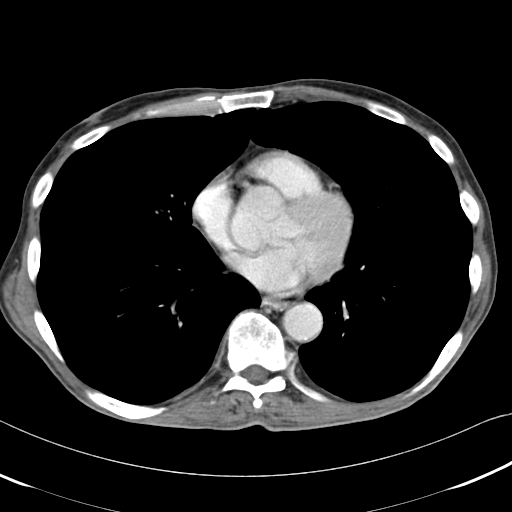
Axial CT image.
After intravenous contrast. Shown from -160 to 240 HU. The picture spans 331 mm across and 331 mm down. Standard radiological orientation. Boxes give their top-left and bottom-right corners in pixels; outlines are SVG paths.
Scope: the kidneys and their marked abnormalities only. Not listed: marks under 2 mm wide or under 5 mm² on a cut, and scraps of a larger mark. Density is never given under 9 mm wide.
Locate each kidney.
This slice is roughly 7 cm above the level of the kidneys and shows no kidney.
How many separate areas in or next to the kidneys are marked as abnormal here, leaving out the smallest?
None.